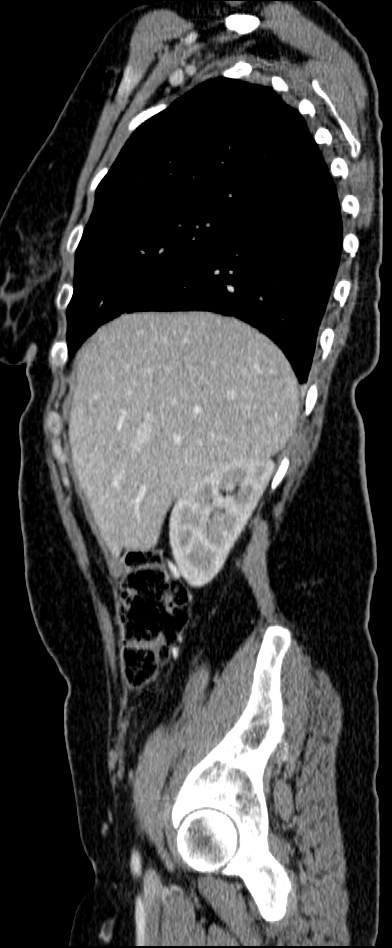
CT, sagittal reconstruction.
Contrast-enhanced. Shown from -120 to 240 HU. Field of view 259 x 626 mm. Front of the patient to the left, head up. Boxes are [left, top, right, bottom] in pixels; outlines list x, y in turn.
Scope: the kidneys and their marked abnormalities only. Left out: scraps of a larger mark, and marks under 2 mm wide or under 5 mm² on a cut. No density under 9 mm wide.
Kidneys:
Right kidney tissue: outline [241, 459, 267, 459, 274, 464, 273, 474, 255, 511, 236, 540, 236, 543, 220, 573, 204, 586, 188, 586, 180, 573, 178, 565, 174, 559, 174, 553, 170, 543, 170, 518, 172, 512, 181, 496, 197, 482, 207, 477, 215, 470, 217, 470, 220, 466, 229, 464, 233, 461, 239, 461].
No focal abnormality is marked in the right kidney on this image.